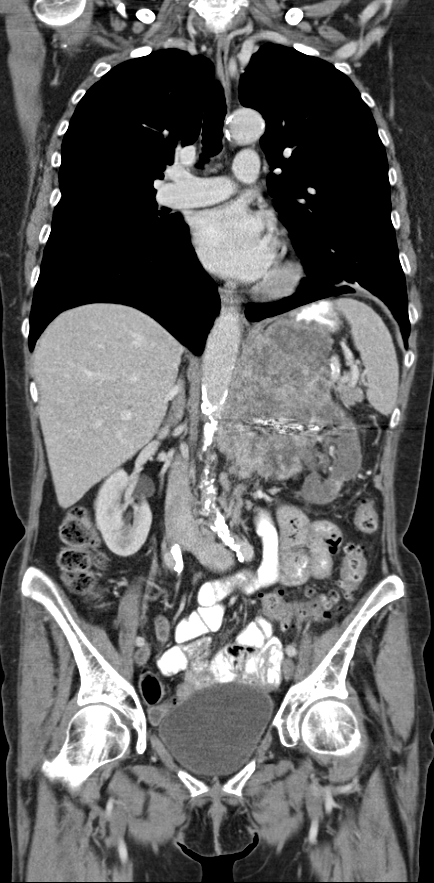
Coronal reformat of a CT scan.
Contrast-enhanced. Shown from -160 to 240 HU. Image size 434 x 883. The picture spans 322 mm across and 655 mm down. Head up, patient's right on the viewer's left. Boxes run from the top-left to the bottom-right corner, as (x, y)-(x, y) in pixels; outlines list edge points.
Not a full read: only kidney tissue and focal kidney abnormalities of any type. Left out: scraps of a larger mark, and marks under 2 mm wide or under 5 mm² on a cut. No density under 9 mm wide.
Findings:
The right renal parenchyma is at (93, 467)-(154, 558). No left kidney on this image.
No focal abnormality is recorded in the right kidney on this cut.